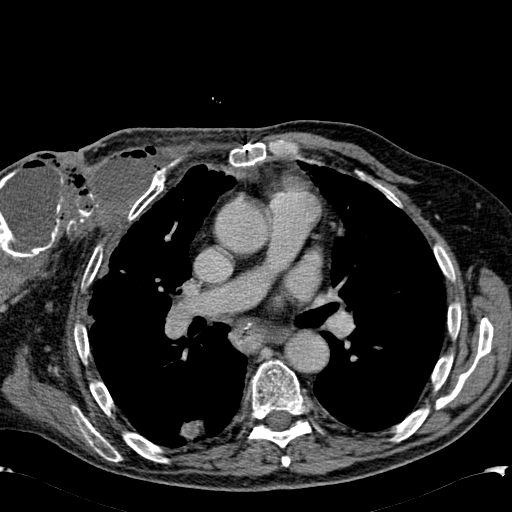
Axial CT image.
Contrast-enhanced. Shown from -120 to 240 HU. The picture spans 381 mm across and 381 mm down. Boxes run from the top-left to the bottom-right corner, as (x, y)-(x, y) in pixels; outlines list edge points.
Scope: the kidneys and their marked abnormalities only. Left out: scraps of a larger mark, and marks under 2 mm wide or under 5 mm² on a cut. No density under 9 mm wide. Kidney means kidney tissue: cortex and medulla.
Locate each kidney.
This slice is about 14 cm above the level of the kidneys and shows no kidney.
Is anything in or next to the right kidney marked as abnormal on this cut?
No.
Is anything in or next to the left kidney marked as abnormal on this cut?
No.